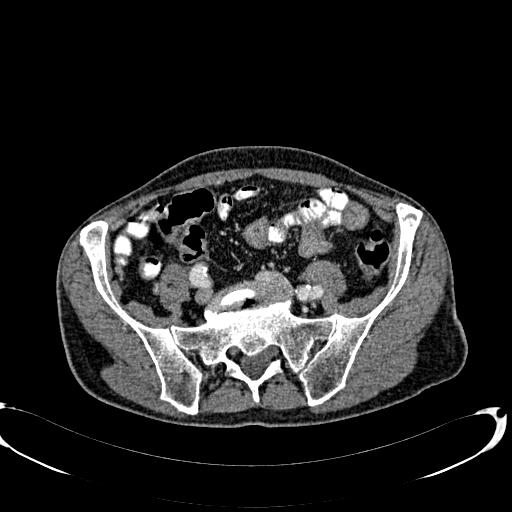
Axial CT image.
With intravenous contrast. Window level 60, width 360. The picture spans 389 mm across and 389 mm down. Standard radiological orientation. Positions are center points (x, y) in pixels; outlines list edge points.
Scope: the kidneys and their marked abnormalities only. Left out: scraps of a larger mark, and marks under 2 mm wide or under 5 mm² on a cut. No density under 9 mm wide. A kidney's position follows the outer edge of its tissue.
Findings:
No kidney is on this slice, which lies roughly 7 cm below the level of the kidney.